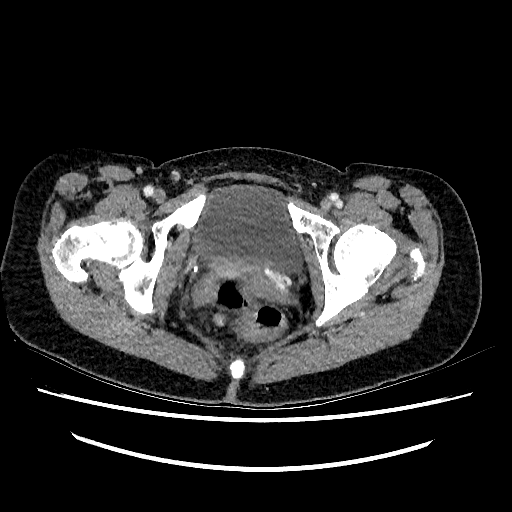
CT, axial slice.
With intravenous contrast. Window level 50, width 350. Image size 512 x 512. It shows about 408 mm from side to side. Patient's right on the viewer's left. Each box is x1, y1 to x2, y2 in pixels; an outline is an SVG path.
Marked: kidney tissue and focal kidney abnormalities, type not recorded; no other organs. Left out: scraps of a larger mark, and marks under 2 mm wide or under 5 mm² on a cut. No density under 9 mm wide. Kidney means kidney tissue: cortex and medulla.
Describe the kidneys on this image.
The slice lies below the level of the kidneys, by about 20 cm; no kidney tissue is cut.